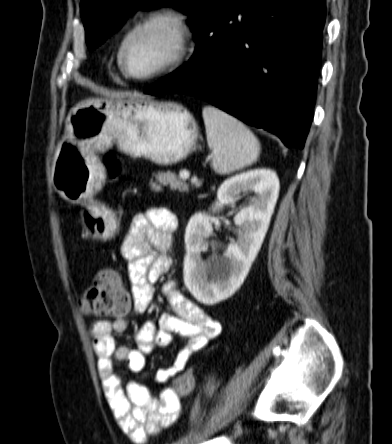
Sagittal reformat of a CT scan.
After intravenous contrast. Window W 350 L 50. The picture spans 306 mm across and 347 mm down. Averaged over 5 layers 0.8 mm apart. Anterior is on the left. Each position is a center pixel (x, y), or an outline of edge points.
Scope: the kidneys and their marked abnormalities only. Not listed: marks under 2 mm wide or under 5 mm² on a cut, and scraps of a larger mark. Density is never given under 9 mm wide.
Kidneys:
Left kidney tissue: outline (257, 169) (267, 169) (273, 171) (277, 175) (280, 182) (277, 202) (269, 222) (268, 230) (261, 244) (259, 252) (240, 289) (232, 296) (226, 298) (215, 305) (206, 306) (193, 296) (185, 285) (183, 277) (183, 266) (186, 253) (185, 232) (187, 223) (191, 217) (197, 212) (206, 212) (212, 215) (211, 224) (213, 231) (212, 234) (210, 234) (207, 237) (208, 241) (203, 246) (202, 260) (205, 262) (203, 266) (207, 269) (206, 276) (209, 278) (229, 278) (232, 274) (232, 260) (224, 254) (228, 245) (237, 237) (237, 228) (235, 222) (236, 215) (238, 212) (250, 204) (255, 195) (253, 192) (243, 193) (233, 205) (228, 205) (219, 211) (211, 210) (217, 198) (218, 189) (225, 180) (235, 175).
| Finding | Site and notes | Size | Density | Location |
|---|---|---|---|---|
| abnormality, left kidney | lower pole | 26 x 22 mm | attenuation near 10 HU, close to water in density | center (217, 267) |